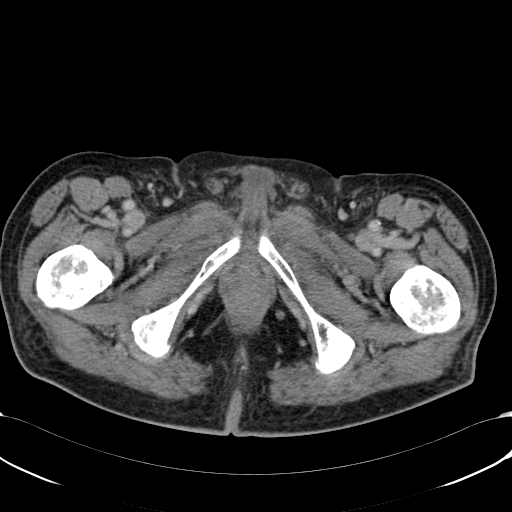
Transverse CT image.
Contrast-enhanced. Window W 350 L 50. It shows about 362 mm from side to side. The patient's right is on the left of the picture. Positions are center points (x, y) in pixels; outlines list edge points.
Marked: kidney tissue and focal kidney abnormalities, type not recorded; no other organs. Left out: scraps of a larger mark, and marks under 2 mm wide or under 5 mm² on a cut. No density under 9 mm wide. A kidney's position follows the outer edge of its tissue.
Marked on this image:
This slice is about 21 cm below the level of the kidneys and shows no kidney.